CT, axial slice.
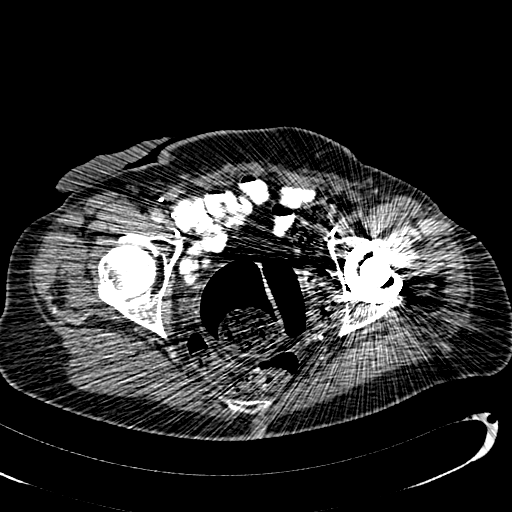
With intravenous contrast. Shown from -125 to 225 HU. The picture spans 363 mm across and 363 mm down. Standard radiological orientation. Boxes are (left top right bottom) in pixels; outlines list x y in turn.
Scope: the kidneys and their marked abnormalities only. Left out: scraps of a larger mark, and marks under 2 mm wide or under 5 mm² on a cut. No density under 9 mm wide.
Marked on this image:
No kidney is on this slice, which lies roughly 12 cm below the level of the kidneys.